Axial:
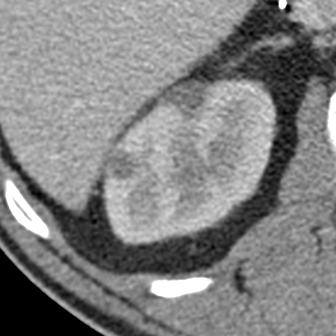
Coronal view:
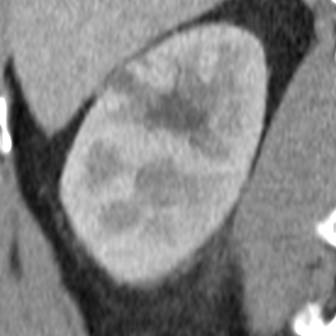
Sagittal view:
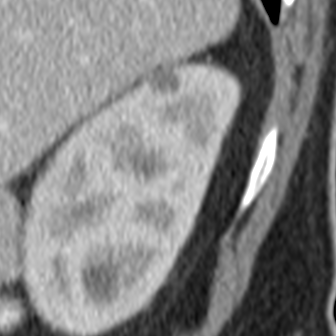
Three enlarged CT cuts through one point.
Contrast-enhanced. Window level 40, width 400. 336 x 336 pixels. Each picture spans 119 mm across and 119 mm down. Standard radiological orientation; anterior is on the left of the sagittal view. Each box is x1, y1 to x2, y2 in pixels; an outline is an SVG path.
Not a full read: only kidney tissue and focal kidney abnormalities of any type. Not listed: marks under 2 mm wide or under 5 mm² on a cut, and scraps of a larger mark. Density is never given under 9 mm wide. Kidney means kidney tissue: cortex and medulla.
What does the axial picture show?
Right kidney tissue: outline M228 80H249L253 83H258L268 91L273 101L275 119L273 121L271 153L268 158L266 169L261 172L258 185L248 197L243 198L236 207L228 210L218 222L210 224L202 229L187 232L185 236L182 237H164L162 239H153L151 241H122L112 229L109 213L107 211V176L114 178H127L131 174V162L117 146V142L126 135L129 127L136 120L142 119L157 102L163 101L164 104L170 105L173 110L181 114H196L200 110L205 109V103L209 101V99L205 95L207 86L224 83Z; the slice crosses its upper third.
13 x 11 mm focal lesion of the right kidney, lateral part, at x1=100 y1=143 x2=133 y2=180; about 40 HU inside, darker than the nearby kidney tissue (about 105 HU).
Focal lesion of the right kidney, anterior part, 16 x 12 mm, at x1=161 y1=78 x2=211 y2=116; about 30 HU inside, hypodense to the adjacent parenchyma (115 HU).
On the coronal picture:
Right kidney tissue: outline M212 22H226L233 26L242 27L247 31L253 32L258 37L266 54V64L268 68L266 110L261 118V131L254 151L253 161L248 176L240 187L233 208L226 213L223 221L212 237L193 254L183 267L171 276L156 281H150L143 285H130L113 276L95 256L68 218L61 199V182L68 160V152L75 144V139L80 131V126L92 110L101 91L110 90L112 94H132L134 92L136 88L132 84L135 79L128 68L129 65L148 64L149 63L147 61H142L141 57L145 56L152 48L159 46L164 40L179 35L184 31Z.
- The right kidney has a focal lesion of 12 x 10 mm, lateral upper third, at x1=101 y1=67 x2=139 y2=97.
- Right renal focal lesion, lateral upper third, at point (142, 63); marked on only a few slices.
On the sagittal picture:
Right kidney tissue: outline M194 64H210L218 66L231 74L239 84V98L236 106L232 110L229 119V128L222 143L219 158L209 175L207 190L196 213L195 221L188 232L168 277L161 284L151 301L141 311L137 312L130 319L124 320L115 328L107 329L97 335H68L59 330L51 328L40 318L35 310L28 287L21 273L29 216V203L37 177L49 164L54 152L63 144L69 134L88 118L96 115L102 108L120 98L125 92L132 90L141 82L148 83L153 94H174L178 88L180 81L176 70Z.
- The right kidney has a focal lesion of 15 x 11 mm, lower third, at x1=82 y1=258 x2=116 y2=303.
- The right kidney has a focal lesion of 12 x 9 mm, upper third, at x1=143 y1=67 x2=182 y2=97.
The focal lesion at x1=100 y1=143 x2=133 y2=180 (axial), x1=101 y1=67 x2=139 y2=97 (coronal) and x1=143 y1=67 x2=182 y2=97 (sagittal) is one and the same: right kidney, lateral upper third, 12 x 12 x 9 mm (transverse x AP x craniocaudal).